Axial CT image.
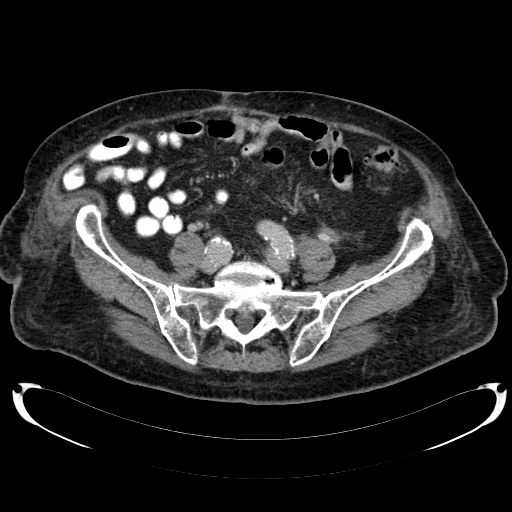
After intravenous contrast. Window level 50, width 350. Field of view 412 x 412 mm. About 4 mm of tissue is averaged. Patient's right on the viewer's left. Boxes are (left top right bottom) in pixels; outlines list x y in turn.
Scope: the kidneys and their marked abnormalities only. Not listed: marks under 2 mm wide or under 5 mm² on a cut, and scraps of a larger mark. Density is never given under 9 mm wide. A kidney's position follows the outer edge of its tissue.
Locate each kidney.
The slice lies below the level of the kidneys, by about 6 cm; no kidney tissue is cut.
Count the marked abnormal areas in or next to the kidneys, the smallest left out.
None.